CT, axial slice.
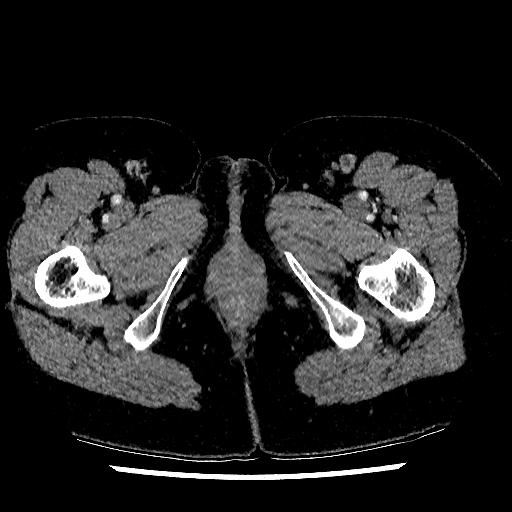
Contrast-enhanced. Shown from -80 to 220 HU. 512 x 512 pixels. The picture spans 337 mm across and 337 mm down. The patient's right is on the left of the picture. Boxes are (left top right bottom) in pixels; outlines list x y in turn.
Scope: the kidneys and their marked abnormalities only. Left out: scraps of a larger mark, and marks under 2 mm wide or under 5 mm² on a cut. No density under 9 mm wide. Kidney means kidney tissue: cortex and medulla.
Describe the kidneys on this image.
No kidney is on this slice, which lies about 23 cm below the level of the kidneys.